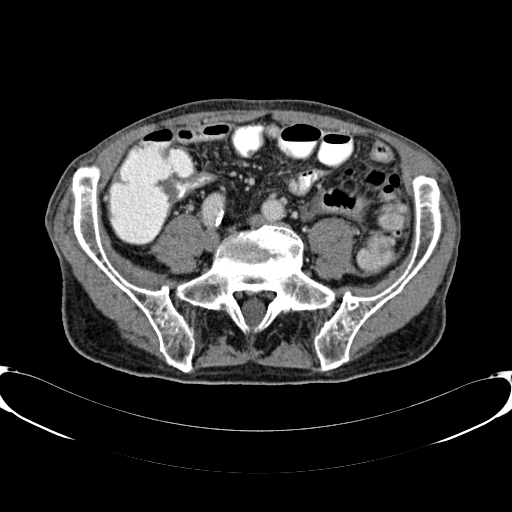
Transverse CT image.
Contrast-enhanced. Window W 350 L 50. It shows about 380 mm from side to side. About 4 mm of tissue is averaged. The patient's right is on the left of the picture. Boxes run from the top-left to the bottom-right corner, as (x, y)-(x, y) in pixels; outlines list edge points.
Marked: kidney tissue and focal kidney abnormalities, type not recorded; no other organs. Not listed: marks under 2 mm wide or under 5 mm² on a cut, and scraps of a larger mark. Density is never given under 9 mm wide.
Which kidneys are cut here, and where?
The slice lies below the level of the kidneys, by about 9 cm; no kidney tissue is cut.
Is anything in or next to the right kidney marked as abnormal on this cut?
No.
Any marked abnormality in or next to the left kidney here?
No.